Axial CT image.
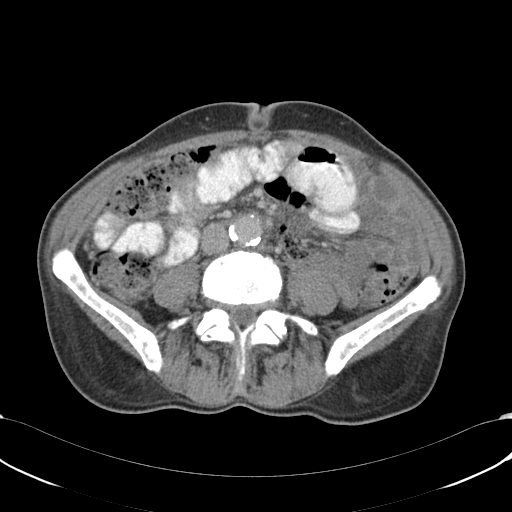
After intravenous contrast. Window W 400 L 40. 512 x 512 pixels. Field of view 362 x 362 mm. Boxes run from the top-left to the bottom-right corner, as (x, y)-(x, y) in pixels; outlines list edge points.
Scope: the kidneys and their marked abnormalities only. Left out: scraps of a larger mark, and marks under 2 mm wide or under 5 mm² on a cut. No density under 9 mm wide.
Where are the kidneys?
This slice is less than 3 cm below the level of the kidneys and shows no kidney.
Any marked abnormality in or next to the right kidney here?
No.
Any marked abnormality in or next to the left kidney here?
No.